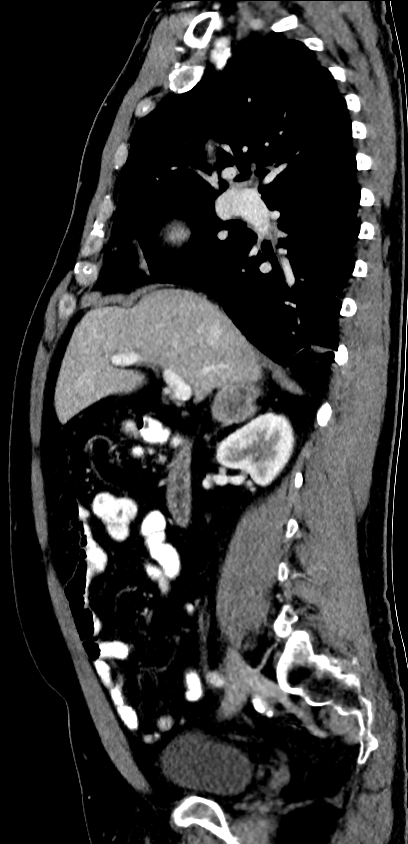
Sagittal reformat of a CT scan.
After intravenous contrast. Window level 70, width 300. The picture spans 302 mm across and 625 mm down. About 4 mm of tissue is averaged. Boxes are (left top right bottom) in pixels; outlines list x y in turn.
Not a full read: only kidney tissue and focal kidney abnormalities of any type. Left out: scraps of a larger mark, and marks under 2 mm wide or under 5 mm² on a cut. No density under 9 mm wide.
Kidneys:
Right kidney tissue: outline (264 414 276 414 283 417 289 423 292 429 294 442 291 455 287 463 275 479 268 486 262 487 258 486 243 471 223 466 217 460 216 457 219 446 225 439 249 423 257 416).
Mass next to the right kidney, 37 x 28 mm, at (211 386 259 426); probably adrenal; about 60 HU inside, darker than the nearby kidney tissue (about 180 HU).